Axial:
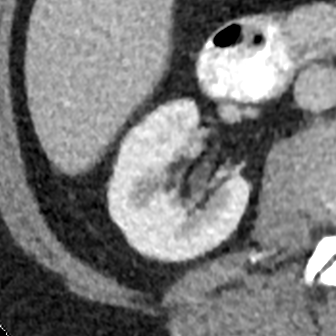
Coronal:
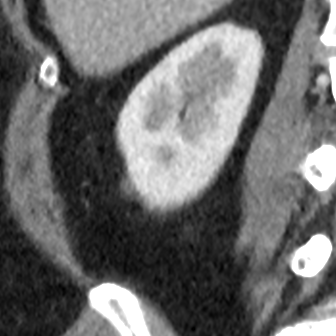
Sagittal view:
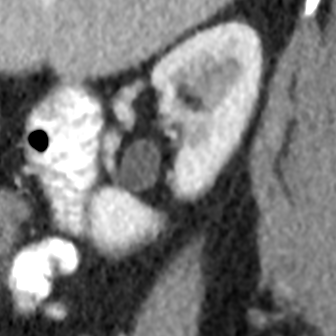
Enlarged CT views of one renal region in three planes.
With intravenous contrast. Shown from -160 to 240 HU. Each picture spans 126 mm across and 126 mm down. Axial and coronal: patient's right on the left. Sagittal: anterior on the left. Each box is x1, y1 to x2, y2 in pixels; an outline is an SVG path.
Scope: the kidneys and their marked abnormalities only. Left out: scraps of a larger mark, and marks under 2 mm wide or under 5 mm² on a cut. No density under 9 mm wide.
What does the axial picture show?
Right kidney tissue: outline M185 102H190L196 108L197 119L187 128L184 141L180 145L181 148L179 153L174 159L171 160L170 170L168 172L164 188L168 198L177 207L193 209L203 202L213 201L216 198L217 191L222 184L230 178L245 180L247 189L246 201L237 224L223 240L212 248L190 255L186 259L171 260L158 258L142 251L126 236L111 213L109 207V188L116 158L124 148L134 130L158 110L176 103Z; the slice crosses its middle third.
The right kidney shows no marked lesion here.
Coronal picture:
Right kidney tissue: outline M222 23H232L240 28L248 29L258 41V52L261 67L250 92L242 123L227 154L213 172L200 185L197 191L188 198L176 204L164 207L158 206L127 183L126 161L125 155L120 146L118 125L129 104L132 94L145 77L157 65L185 41L205 29Z.
The right kidney shows no marked lesion here.
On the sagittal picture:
Right kidney tissue: in two parts, outline M106 189L117 190L143 207L154 219L155 225L153 228L139 239L126 243L118 248L99 244L93 223V205L99 193Z and outline M231 21H241L246 23L253 30L259 45V85L251 115L248 124L241 132L230 153L210 178L198 191L182 192L178 181V155L184 134L185 105L184 104L178 110L167 109L163 105L161 89L153 82V72L154 69L167 56L186 41Z.
No focal abnormality is marked in the right kidney on this image.